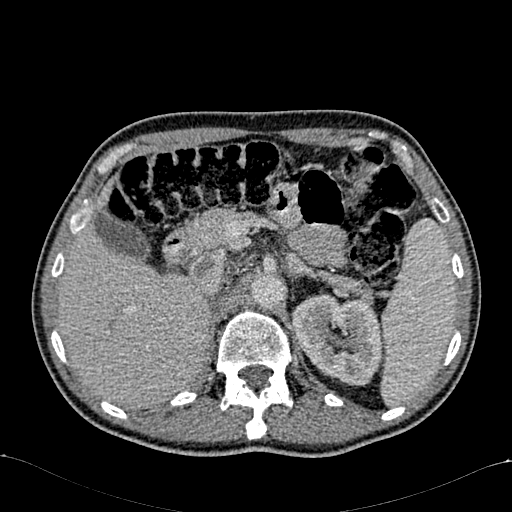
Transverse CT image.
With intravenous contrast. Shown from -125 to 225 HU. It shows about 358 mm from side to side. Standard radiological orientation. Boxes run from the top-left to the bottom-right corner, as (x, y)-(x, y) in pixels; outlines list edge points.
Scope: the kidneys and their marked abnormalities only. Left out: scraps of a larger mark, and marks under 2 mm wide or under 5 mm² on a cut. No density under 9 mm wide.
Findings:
No right kidney on this image. Left kidney tissue: (291, 293)-(384, 388), at the level of its upper pole.
No focal abnormality is marked in the left kidney on this image.